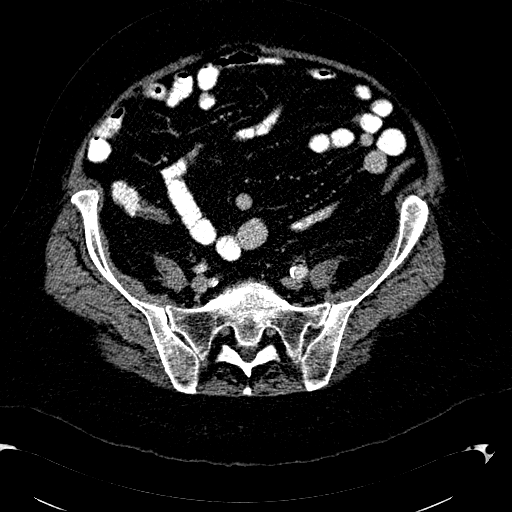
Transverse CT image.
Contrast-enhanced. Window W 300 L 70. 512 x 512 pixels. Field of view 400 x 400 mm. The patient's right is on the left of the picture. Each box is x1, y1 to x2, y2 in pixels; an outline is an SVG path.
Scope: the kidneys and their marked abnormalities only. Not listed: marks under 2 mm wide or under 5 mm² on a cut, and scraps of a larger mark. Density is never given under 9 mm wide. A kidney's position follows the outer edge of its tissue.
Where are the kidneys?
The slice lies below the level of the kidneys, by roughly 7 cm; no kidney tissue is cut.
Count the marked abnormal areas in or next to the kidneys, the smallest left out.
None.